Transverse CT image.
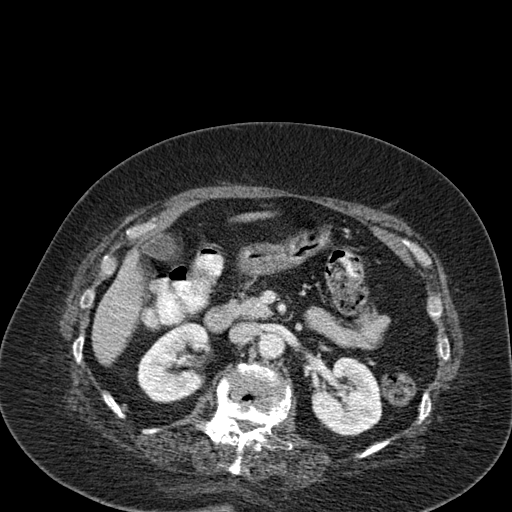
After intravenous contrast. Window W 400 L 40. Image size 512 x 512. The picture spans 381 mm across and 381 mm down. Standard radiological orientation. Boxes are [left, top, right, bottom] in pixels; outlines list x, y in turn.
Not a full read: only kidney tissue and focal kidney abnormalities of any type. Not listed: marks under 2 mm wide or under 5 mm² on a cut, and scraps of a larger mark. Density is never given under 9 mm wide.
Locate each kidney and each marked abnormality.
Right kidney tissue: [136, 322, 209, 405], cut through its mid portion. Left kidney [310, 357, 384, 437].
No focal abnormality is marked in either kidney on this image.